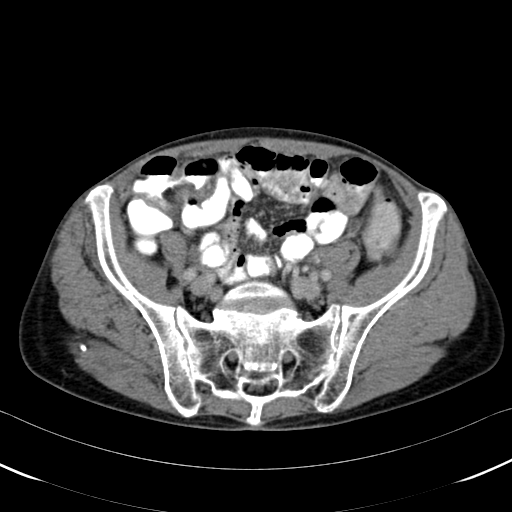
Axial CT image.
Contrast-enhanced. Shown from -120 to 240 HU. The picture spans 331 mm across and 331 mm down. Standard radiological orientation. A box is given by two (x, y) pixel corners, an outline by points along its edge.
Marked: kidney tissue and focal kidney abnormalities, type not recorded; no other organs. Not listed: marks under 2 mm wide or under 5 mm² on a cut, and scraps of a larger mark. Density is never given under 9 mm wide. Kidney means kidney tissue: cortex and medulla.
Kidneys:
The slice lies below the level of the kidneys, by roughly 3 cm; no kidney tissue is cut.